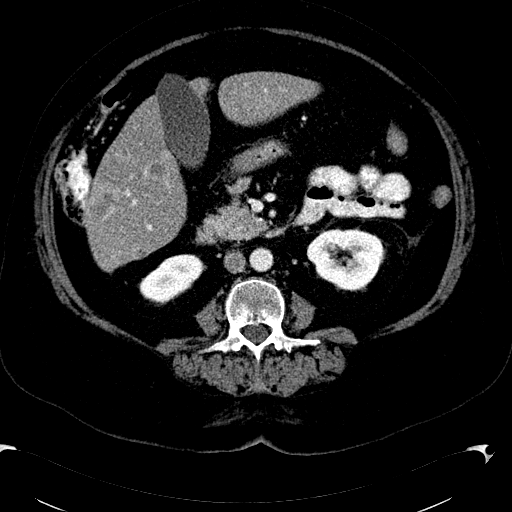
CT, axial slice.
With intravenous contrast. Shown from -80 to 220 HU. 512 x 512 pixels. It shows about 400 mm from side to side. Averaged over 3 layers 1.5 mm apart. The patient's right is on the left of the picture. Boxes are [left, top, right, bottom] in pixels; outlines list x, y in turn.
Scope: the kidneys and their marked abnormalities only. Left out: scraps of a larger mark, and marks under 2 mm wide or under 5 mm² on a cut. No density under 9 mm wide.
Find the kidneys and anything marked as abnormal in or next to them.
Right kidney tissue: [140, 253, 204, 304], cut through its lower pole. Left kidney [305, 228, 385, 293].
No focal abnormality is marked in either kidney on this image.